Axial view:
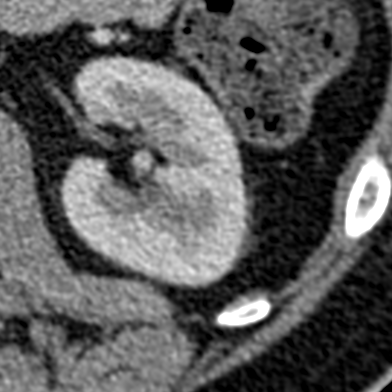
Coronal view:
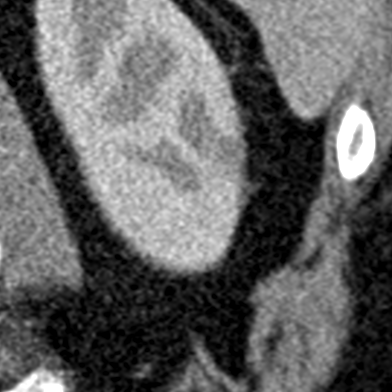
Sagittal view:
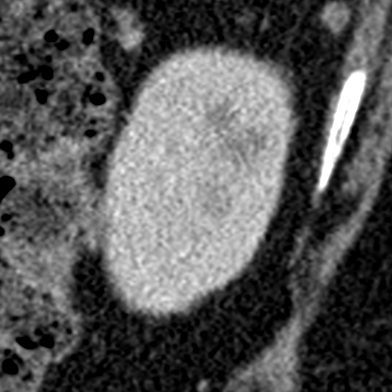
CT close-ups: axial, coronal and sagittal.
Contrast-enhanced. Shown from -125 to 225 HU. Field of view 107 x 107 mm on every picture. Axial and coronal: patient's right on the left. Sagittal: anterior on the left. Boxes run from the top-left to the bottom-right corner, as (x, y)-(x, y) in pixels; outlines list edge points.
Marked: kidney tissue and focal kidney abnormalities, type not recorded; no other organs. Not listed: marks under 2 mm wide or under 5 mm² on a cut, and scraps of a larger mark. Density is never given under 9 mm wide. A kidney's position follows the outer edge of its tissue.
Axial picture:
Left kidney (57, 54)-(251, 292), cut through its middle third.
The left kidney shows no marked lesion here.
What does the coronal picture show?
Left kidney (34, 0)-(248, 276) (partly outside the picture).
No focal abnormality is marked in the left kidney on this image.
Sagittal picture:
Left kidney tissue: (98, 50)-(298, 315).
No lesion is recorded in the left kidney on this cut.